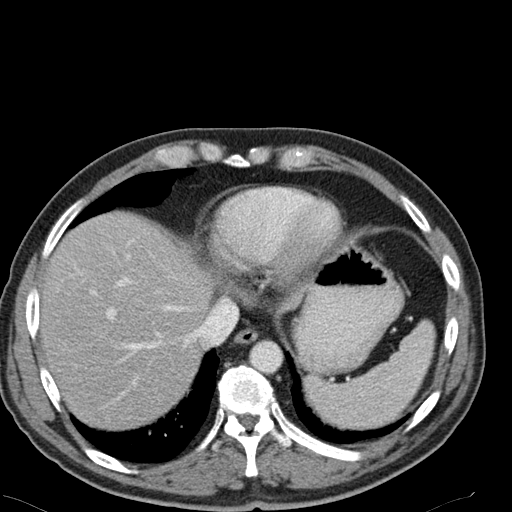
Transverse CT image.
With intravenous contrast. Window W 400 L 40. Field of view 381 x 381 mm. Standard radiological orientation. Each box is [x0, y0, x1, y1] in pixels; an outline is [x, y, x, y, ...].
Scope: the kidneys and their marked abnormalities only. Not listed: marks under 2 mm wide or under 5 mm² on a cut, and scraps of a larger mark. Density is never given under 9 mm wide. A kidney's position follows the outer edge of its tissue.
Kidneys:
The slice lies above the level of the kidneys, by about 6 cm; no kidney tissue is cut.